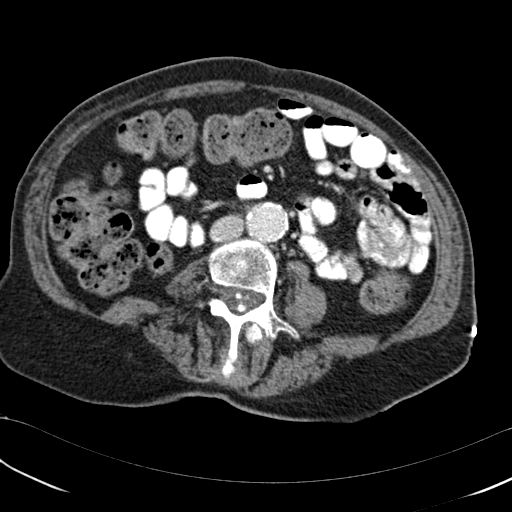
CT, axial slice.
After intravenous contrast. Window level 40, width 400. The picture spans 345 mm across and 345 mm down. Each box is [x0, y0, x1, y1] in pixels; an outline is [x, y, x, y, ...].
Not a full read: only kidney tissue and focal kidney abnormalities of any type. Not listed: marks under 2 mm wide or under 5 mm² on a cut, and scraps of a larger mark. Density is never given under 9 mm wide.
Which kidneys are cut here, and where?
This slice is less than 3 cm below the level of the kidney and shows no kidney.
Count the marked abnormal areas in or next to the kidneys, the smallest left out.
None.